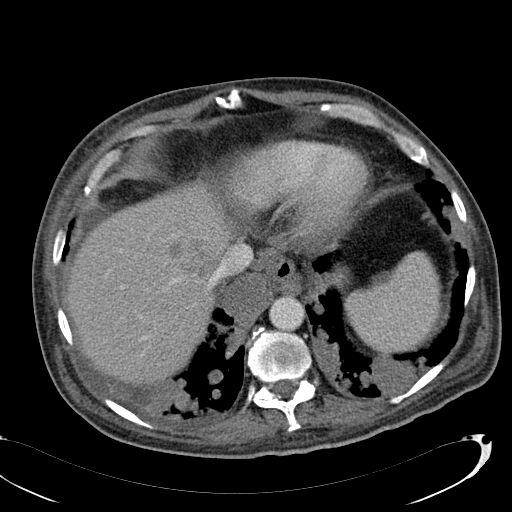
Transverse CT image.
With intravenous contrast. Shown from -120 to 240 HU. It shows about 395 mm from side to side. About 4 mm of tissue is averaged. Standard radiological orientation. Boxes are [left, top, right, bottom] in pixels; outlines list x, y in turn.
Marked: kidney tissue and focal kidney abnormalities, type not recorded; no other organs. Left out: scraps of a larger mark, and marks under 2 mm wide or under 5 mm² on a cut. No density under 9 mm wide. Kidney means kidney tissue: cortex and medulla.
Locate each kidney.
The slice lies above the level of the kidneys, by about 3 cm; no kidney tissue is cut.
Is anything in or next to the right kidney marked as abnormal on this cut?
No.
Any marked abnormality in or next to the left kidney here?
No.